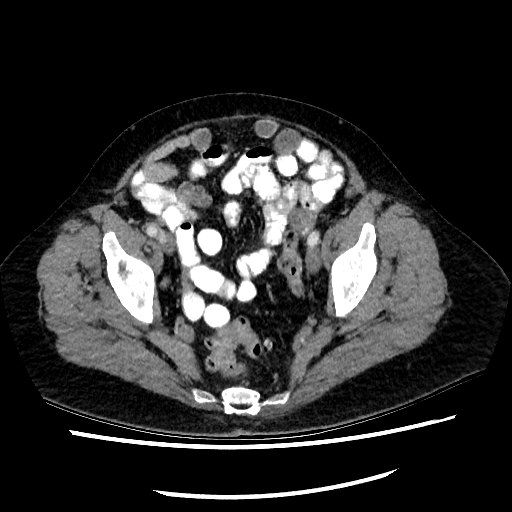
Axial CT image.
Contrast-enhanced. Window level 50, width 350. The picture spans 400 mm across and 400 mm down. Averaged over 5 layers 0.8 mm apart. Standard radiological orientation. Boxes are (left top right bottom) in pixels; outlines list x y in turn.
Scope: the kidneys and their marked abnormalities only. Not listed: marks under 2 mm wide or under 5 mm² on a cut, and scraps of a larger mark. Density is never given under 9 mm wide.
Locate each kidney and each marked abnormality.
This slice is roughly 10 cm below the level of the kidneys and shows no kidney.